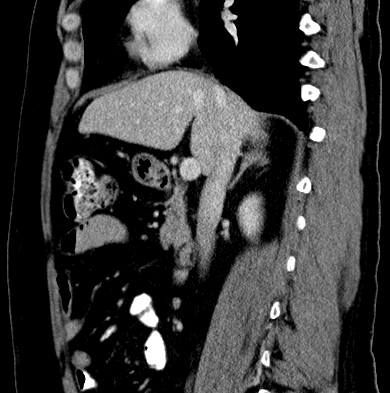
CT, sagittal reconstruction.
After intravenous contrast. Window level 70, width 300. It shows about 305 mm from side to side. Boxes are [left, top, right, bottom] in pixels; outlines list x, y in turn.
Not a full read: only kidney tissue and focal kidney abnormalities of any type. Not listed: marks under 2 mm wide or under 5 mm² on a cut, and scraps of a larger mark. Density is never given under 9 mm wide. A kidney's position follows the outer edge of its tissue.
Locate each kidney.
Right kidney [237, 192, 263, 239].
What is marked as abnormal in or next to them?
The right kidney shows no marked lesion here.